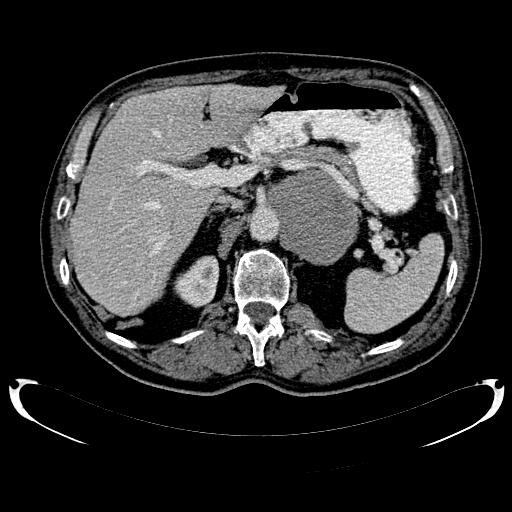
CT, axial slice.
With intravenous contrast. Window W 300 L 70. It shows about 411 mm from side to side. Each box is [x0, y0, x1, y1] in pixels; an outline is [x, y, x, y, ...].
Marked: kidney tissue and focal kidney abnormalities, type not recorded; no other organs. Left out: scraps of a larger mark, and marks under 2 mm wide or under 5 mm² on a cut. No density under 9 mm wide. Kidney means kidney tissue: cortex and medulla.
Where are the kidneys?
The right renal parenchyma is at [173, 254, 221, 308]. No left kidney on this image.
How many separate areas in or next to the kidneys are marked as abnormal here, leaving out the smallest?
None.
No focal abnormality is marked in the right kidney on this image.